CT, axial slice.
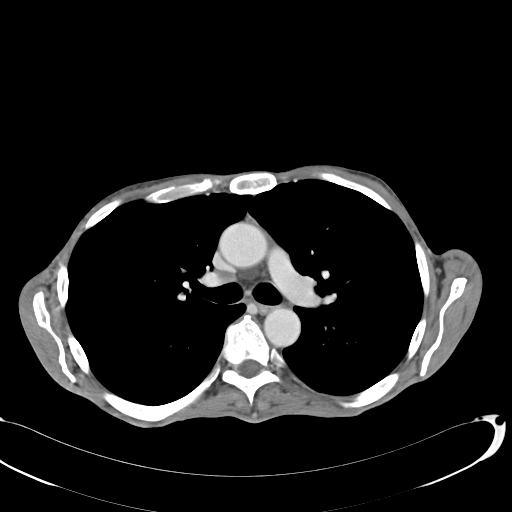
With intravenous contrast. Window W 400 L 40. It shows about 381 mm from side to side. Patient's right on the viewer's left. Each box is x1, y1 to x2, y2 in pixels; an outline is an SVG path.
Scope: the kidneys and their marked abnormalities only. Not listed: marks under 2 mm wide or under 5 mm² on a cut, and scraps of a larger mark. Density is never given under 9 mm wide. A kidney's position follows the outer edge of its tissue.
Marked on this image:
This slice is roughly 22 cm above the level of the kidney and shows no kidney.